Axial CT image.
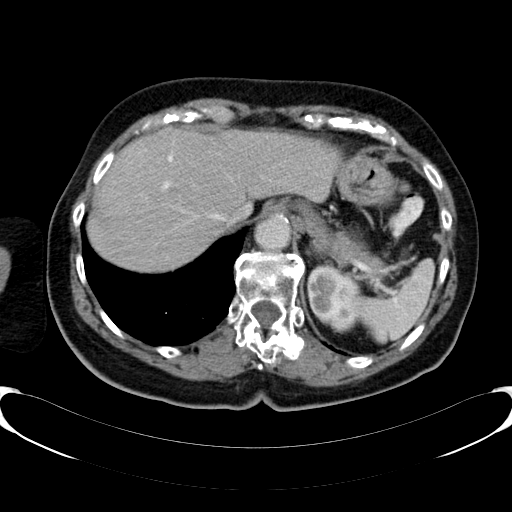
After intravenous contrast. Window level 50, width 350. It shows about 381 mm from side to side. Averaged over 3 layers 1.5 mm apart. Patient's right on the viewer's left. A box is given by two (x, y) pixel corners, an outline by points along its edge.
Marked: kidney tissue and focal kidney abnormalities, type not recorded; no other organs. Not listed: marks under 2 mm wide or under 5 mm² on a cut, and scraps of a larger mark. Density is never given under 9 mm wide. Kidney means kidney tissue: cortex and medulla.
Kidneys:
No right kidney on this image. Left kidney tissue: outline (317, 268) (335, 268) (342, 275) (351, 279) (357, 285) (358, 293) (352, 302) (355, 322) (350, 327) (345, 329) (338, 329) (334, 327) (329, 320) (321, 320) (311, 309) (311, 300) (311, 299) (309, 301) (308, 295) (308, 282) (312, 271), cut through its upper pole.
Left renal focal lesion, at (340, 310)-(348, 316); only its edge is cut here.